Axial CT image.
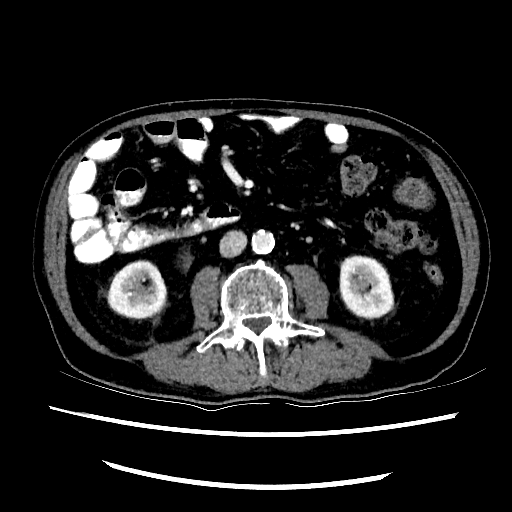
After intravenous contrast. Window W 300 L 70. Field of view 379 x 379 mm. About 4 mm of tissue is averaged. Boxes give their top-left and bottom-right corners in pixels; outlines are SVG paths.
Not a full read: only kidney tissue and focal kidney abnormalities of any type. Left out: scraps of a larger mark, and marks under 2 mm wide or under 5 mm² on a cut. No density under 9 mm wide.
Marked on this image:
The right renal parenchyma is at x1=106 y1=259 x2=168 y2=322, cut through its lower pole. Left kidney tissue: x1=338 y1=253 x2=395 y2=321, cut through its lower pole.
No focal abnormality is marked in either kidney on this image.